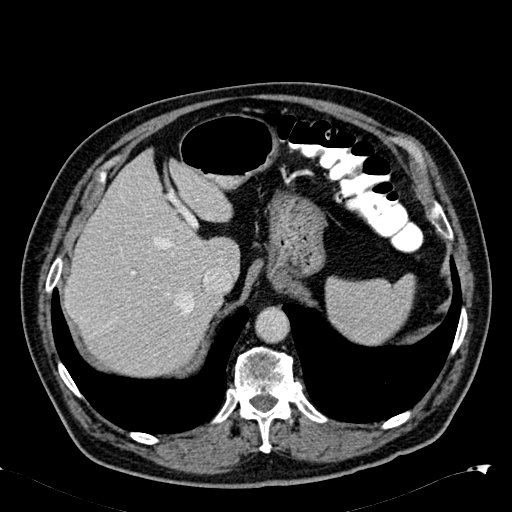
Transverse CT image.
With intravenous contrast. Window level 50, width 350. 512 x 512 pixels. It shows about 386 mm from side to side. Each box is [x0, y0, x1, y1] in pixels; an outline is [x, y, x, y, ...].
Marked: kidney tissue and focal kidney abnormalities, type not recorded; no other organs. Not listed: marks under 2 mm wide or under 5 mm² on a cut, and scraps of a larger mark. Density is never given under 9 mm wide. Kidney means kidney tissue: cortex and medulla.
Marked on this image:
No kidney is on this slice, which lies about 5 cm above the level of the kidney.